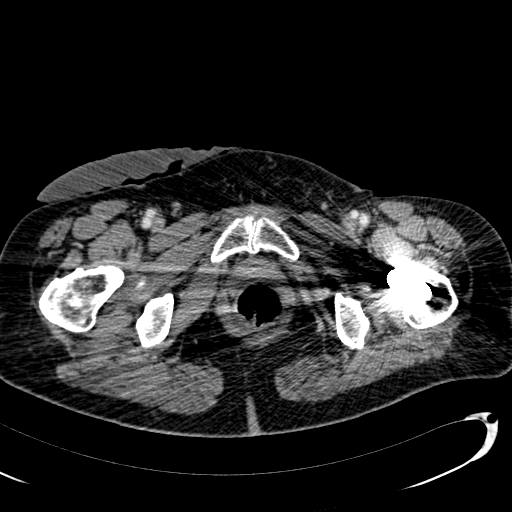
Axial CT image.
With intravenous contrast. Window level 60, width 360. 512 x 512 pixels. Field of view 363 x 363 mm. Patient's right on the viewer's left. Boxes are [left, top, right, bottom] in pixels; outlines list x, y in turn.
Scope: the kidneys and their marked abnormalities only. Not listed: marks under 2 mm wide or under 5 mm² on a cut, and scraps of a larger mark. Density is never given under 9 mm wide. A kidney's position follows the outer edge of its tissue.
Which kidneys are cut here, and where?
No kidney is on this slice, which lies roughly 16 cm below the level of the kidneys.
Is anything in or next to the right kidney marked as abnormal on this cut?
No.
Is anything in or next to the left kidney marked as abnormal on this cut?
No.